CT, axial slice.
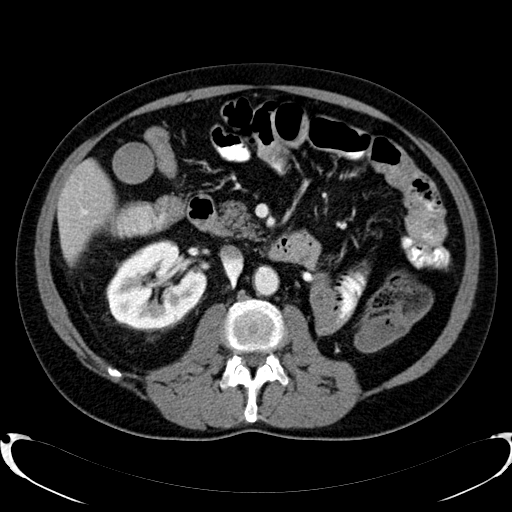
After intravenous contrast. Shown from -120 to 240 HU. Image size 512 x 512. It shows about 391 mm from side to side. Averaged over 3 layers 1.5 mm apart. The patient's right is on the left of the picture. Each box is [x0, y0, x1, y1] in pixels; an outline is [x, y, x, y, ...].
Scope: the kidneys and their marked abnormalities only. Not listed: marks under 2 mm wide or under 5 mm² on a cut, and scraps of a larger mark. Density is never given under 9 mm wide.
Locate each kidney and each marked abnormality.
Right kidney tissue: outline [158, 242, 170, 242, 171, 244, 178, 247, 178, 263, 168, 274, 162, 276, 161, 278, 157, 275, 156, 271, 150, 272, 148, 276, 145, 278, 147, 282, 145, 282, 144, 284, 152, 284, 152, 293, 151, 297, 149, 298, 150, 302, 157, 301, 159, 304, 160, 304, 164, 300, 165, 295, 168, 294, 170, 289, 172, 289, 175, 285, 180, 283, 182, 279, 192, 270, 194, 273, 202, 271, 206, 276, 206, 289, 204, 290, 203, 295, 200, 297, 198, 302, 192, 307, 189, 312, 181, 320, 174, 323, 173, 325, 163, 327, 162, 329, 136, 329, 135, 327, 127, 325, 126, 323, 119, 322, 113, 316, 110, 309, 109, 298, 107, 297, 107, 289, 109, 288, 111, 280, 117, 274, 120, 266, 127, 259, 129, 259, 132, 255, 138, 253, 144, 247, 157, 244], at the level of its middle third. There is no left kidney.
The right kidney has a focal lesion of 0.6 x 0.5 cm, medial part, at [192, 265, 200, 274].